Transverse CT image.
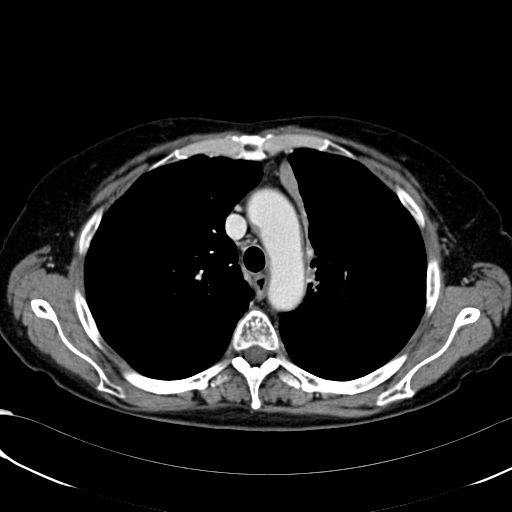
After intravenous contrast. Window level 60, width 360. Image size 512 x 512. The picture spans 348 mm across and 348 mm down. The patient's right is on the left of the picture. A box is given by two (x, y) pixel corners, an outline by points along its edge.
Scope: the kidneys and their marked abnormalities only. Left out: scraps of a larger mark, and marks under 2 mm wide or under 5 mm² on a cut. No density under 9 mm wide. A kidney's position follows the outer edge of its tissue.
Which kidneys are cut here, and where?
The slice lies above the level of the kidneys, by roughly 19 cm; no kidney tissue is cut.
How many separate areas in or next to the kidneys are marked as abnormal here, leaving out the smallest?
None.